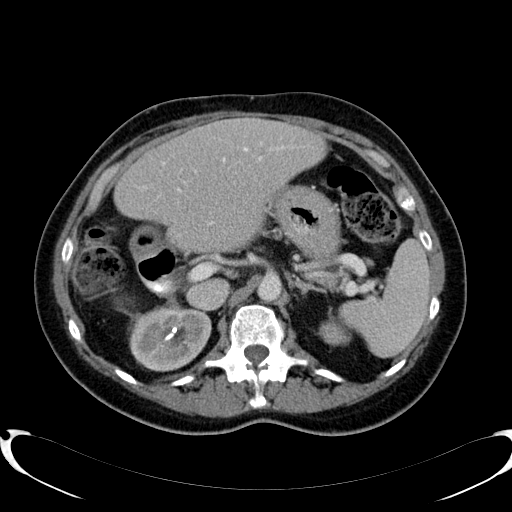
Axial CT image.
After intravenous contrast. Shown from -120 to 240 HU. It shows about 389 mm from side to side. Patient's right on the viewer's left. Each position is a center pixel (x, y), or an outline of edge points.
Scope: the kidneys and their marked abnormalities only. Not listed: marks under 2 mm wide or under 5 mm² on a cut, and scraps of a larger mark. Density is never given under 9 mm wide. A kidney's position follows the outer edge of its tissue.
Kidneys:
Right kidney tissue: outline (161, 307) (197, 310) (207, 315) (212, 324) (211, 335) (208, 339) (207, 344) (204, 346) (200, 353) (186, 365) (176, 370) (166, 372) (146, 369) (134, 357) (132, 353) (132, 348) (130, 347) (130, 336) (132, 335) (132, 330) (138, 317), at the level of its upper third. Left kidney tissue: outline (329, 322) (335, 322) (345, 328) (347, 333) (347, 339) (345, 342) (340, 344) (334, 344) (333, 343) (328, 343) (325, 341) (325, 339) (321, 333) (321, 327); the slice crosses its upper third.
No focal abnormality is marked in either kidney on this image.